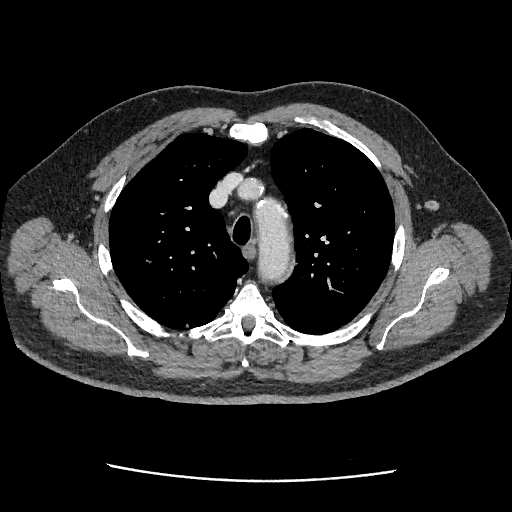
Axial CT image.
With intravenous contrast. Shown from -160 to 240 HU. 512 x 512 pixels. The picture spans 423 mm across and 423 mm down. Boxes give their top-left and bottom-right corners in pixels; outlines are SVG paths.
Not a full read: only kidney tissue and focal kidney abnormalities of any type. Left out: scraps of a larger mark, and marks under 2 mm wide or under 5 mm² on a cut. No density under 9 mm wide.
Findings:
This slice is about 21 cm above the level of the kidneys and shows no kidney.